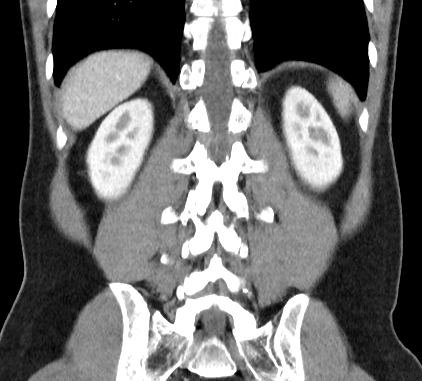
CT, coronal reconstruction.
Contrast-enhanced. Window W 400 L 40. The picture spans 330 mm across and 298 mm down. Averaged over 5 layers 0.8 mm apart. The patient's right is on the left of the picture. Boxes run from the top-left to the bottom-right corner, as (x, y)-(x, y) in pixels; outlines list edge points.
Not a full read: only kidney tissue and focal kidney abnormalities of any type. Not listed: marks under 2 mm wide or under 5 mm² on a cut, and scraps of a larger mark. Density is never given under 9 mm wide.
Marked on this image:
Right kidney tissue: outline (136, 99) (145, 99) (151, 104) (151, 111) (153, 115) (153, 129) (147, 139) (148, 145) (144, 149) (144, 156) (137, 167) (135, 176) (129, 182) (126, 189) (117, 197) (103, 197) (95, 190) (91, 181) (87, 166) (89, 148) (95, 140) (98, 131) (106, 118) (122, 103). Left kidney tissue: outline (292, 86) (301, 86) (314, 96) (332, 121) (333, 127) (336, 130) (340, 140) (341, 156) (343, 162) (341, 172) (334, 182) (324, 188) (313, 188) (308, 185) (300, 177) (293, 162) (288, 156) (288, 148) (284, 136) (284, 120) (282, 114) (286, 93) (288, 89).
No focal abnormality is marked in either kidney on this image.